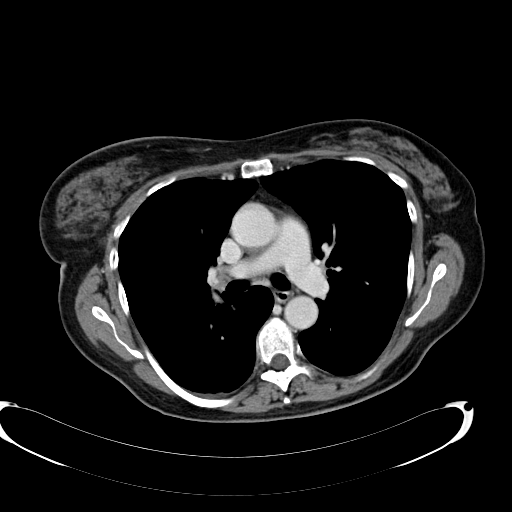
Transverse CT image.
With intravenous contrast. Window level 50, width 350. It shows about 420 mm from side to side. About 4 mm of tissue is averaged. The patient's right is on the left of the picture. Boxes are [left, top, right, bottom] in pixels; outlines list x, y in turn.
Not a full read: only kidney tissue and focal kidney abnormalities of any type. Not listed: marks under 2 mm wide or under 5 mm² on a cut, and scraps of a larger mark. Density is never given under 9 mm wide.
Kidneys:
This slice is about 15 cm above the level of the kidneys and shows no kidney.